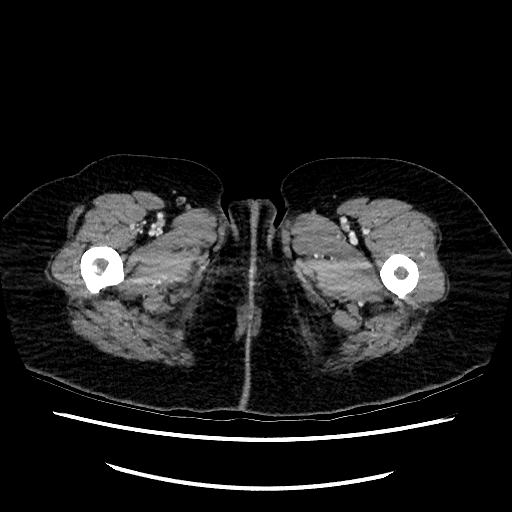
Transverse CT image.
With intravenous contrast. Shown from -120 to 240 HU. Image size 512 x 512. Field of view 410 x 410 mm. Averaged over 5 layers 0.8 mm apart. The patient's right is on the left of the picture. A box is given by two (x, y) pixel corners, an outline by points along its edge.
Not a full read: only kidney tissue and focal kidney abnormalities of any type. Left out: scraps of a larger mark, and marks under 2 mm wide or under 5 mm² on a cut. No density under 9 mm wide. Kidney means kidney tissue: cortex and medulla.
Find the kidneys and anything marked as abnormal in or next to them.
The slice lies below the level of the kidneys, by roughly 21 cm; no kidney tissue is cut.